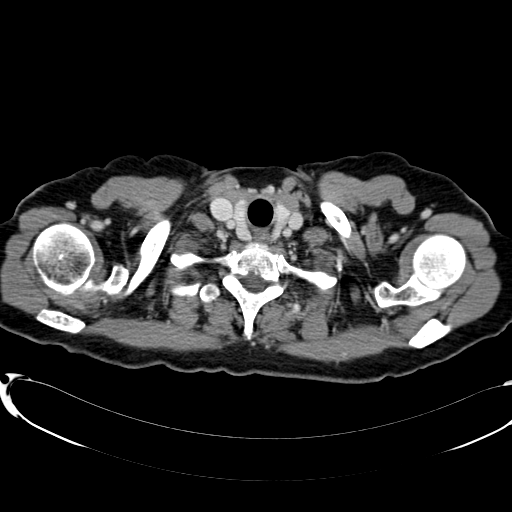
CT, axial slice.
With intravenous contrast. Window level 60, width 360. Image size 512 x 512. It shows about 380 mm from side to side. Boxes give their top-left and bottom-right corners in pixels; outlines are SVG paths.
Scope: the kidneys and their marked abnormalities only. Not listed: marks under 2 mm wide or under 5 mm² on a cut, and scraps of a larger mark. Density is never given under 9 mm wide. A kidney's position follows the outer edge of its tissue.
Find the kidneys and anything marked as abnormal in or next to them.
No kidney is on this slice, which lies about 29 cm above the level of the kidneys.